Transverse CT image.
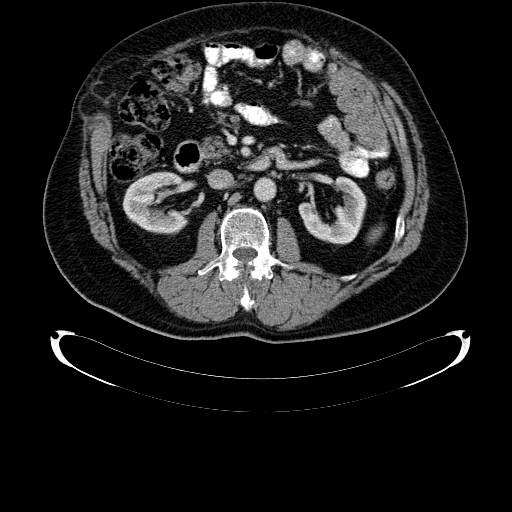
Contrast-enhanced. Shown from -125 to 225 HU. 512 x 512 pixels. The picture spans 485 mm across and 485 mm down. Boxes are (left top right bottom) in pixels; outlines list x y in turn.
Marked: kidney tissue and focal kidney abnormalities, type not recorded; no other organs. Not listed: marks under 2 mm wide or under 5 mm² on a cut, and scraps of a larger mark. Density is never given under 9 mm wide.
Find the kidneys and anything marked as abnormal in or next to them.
Right kidney (122 170 191 237), at the level of its interpolar region. Left kidney (297 175 368 246); the slice crosses its interpolar region.
The left kidney shows no marked lesion here.